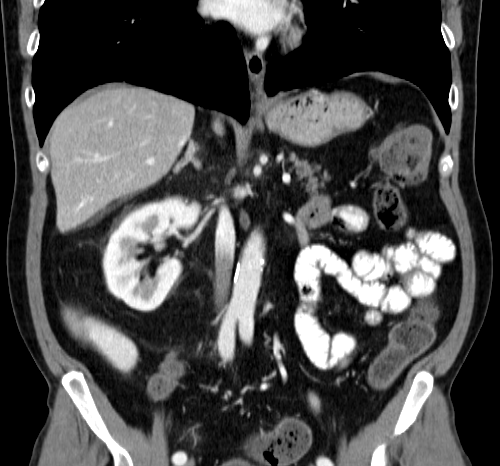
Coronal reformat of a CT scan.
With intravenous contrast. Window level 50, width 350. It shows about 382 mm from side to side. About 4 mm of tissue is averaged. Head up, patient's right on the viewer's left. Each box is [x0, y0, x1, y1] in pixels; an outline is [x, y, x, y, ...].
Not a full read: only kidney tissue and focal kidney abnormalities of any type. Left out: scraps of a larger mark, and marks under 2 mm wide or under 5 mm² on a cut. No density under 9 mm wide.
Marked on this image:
Right kidney [101, 196, 201, 314]. The left renal fossa holds no kidney.
Right renal focal lesion, at [185, 229, 191, 234]; only its edge is cut here.